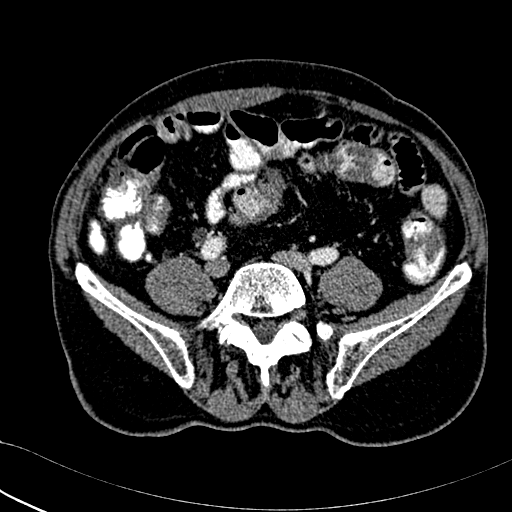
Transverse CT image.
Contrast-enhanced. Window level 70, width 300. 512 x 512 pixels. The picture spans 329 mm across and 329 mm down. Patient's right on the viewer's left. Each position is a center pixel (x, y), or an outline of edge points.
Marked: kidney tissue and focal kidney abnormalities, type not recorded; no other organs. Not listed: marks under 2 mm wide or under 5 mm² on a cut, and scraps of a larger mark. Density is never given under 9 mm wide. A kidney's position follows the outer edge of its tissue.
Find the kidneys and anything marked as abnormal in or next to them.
The slice lies below the level of the kidney, by roughly 5 cm; no kidney tissue is cut.